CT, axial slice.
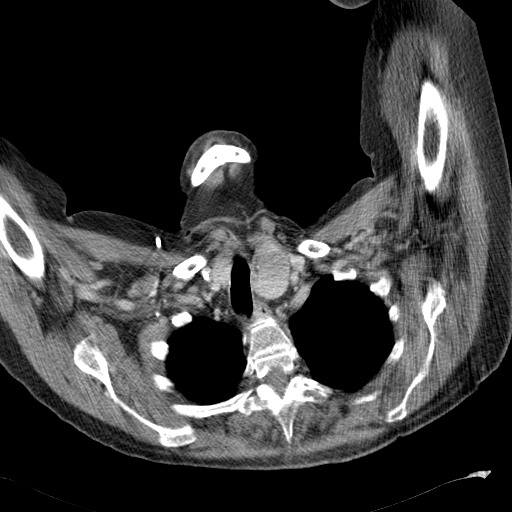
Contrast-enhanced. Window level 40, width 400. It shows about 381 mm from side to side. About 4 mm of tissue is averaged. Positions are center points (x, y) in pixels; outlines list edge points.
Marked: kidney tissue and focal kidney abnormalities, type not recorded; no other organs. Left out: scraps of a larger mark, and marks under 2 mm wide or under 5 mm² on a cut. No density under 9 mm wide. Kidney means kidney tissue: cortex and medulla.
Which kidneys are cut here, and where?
No kidney is on this slice, which lies roughly 19 cm above the level of the kidneys.
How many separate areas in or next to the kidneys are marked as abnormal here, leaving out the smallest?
None.